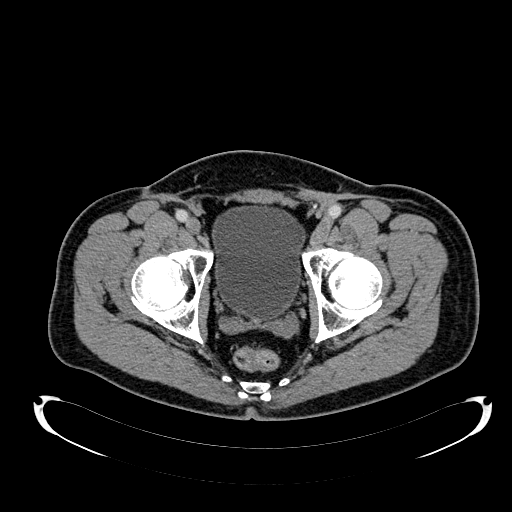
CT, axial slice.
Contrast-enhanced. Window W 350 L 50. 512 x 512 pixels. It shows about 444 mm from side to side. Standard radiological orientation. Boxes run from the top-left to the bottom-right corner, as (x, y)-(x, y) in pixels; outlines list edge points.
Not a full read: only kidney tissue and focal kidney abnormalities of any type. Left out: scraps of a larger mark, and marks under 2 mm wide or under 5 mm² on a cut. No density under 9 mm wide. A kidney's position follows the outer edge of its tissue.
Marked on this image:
This slice is roughly 16 cm below the level of the kidneys and shows no kidney.